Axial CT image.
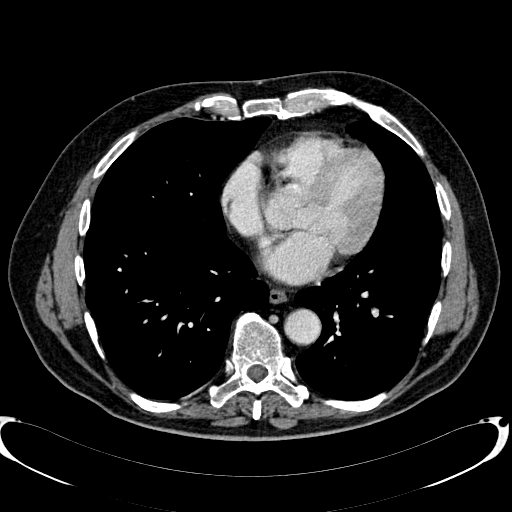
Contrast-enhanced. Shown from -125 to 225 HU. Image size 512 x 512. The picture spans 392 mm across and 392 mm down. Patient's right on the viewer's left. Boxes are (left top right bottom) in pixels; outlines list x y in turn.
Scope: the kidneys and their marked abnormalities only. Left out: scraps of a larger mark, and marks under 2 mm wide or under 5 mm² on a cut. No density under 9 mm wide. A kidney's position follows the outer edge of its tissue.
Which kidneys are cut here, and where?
The slice lies above the level of the kidneys, by about 9 cm; no kidney tissue is cut.
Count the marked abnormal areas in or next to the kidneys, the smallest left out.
None.